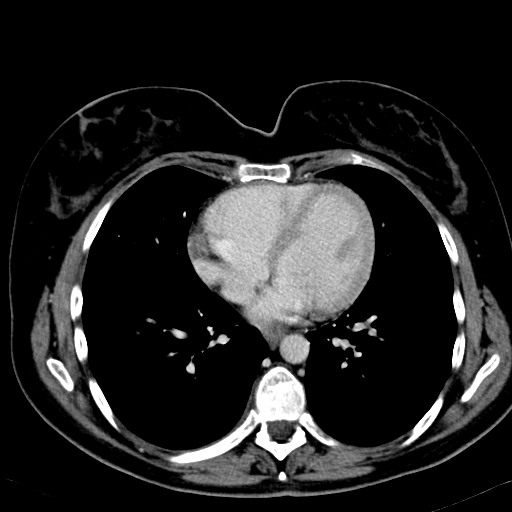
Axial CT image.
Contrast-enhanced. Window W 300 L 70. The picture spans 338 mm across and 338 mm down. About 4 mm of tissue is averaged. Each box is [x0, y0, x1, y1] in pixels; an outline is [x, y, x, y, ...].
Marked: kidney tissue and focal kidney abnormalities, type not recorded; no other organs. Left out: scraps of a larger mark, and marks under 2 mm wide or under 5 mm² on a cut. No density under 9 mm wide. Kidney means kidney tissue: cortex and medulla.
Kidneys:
No kidney is on this slice, which lies roughly 8 cm above the level of the kidneys.